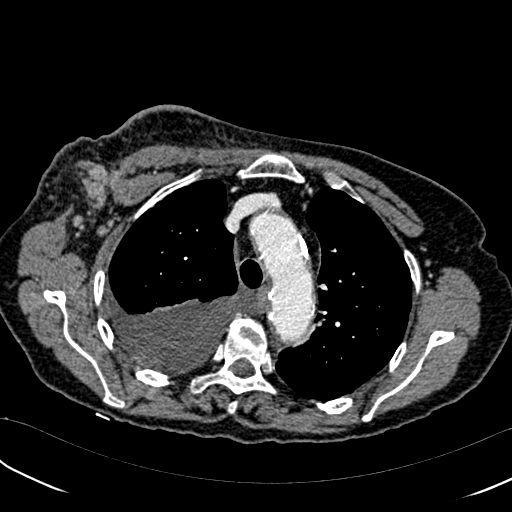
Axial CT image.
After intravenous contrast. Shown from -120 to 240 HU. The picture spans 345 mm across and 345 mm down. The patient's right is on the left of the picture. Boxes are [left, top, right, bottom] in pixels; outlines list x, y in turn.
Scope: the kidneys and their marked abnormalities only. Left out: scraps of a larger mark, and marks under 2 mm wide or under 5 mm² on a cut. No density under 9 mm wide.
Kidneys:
This slice is about 18 cm above the level of the kidney and shows no kidney.